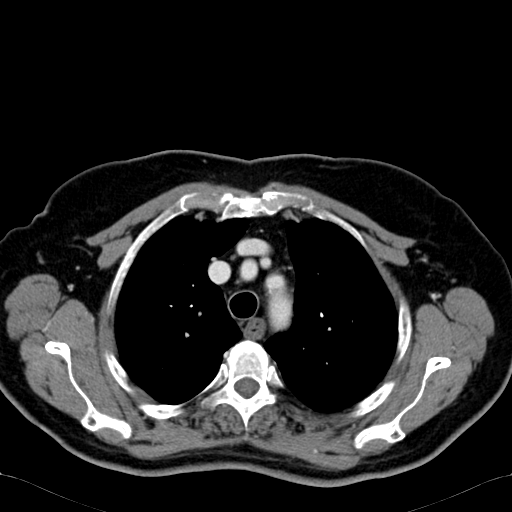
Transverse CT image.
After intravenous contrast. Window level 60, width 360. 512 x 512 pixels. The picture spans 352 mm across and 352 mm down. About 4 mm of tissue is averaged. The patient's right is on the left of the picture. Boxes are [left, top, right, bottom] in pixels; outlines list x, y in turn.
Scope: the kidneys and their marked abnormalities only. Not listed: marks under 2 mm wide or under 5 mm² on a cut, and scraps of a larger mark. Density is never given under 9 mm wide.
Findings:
This slice is roughly 21 cm above the level of the kidney and shows no kidney.